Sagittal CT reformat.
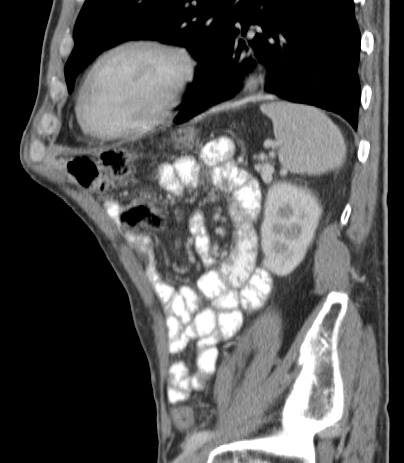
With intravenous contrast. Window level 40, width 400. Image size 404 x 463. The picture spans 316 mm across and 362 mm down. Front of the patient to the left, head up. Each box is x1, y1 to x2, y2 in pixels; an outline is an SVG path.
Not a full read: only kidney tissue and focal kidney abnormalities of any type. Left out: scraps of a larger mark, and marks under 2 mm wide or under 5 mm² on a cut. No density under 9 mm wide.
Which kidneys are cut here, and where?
Left kidney tissue: x1=259 y1=179 x2=324 y2=279.
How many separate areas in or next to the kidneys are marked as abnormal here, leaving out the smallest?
None.
The left kidney shows no marked abnormality here.